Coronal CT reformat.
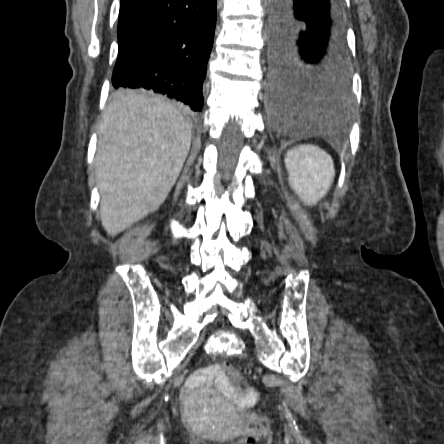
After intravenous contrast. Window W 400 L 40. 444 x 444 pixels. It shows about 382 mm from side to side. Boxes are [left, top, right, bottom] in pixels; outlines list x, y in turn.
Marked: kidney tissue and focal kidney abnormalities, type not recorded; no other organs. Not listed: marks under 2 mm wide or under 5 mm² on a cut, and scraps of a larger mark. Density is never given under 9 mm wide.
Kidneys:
No right kidney on this image. Left kidney tissue: outline [298, 145, 319, 146, 330, 155, 334, 166, 333, 182, 329, 187, 326, 196, 322, 197, 317, 202, 314, 202, 313, 207, 308, 205, 307, 202, 300, 202, 299, 194, 292, 188, 291, 181, 288, 179, 288, 173, 286, 171, 285, 155, 287, 154, 290, 148].
No focal abnormality is marked in the left kidney on this image.